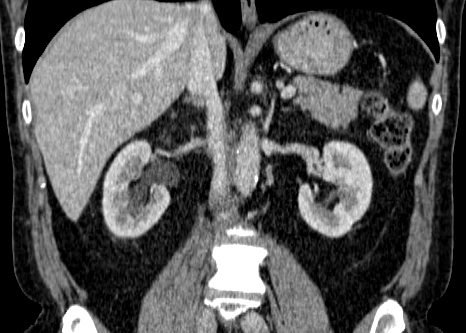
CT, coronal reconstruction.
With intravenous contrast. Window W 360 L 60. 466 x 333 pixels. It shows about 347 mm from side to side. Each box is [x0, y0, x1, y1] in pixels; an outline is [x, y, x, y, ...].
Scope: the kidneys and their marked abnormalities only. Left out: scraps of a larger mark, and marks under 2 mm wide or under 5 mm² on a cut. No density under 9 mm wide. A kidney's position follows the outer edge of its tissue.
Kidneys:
The right renal parenchyma is at [101, 138, 172, 242]. The left renal parenchyma is at [296, 139, 375, 240].
No focal lesion is recorded in either kidney on this cut.